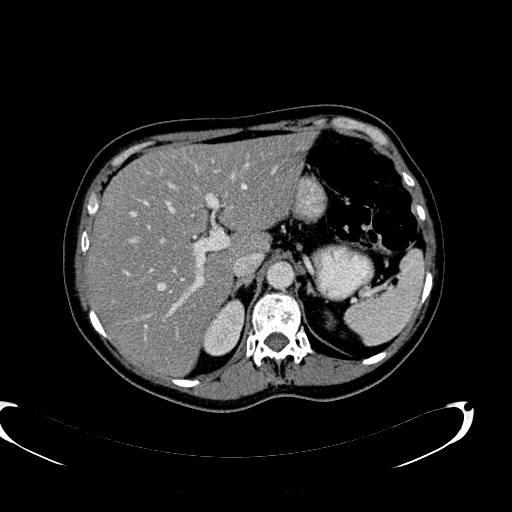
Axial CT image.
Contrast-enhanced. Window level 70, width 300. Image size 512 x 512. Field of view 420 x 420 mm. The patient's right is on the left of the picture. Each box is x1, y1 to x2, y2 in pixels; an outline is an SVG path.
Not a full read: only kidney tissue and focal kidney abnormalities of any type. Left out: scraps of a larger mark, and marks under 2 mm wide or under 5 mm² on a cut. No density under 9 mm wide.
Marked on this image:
The right renal parenchyma is at x1=202 y1=299 x2=246 y2=357, cut through its upper pole. Left kidney tissue: x1=325 y1=311 x2=336 y2=329.
No focal abnormality is marked in either kidney on this image.